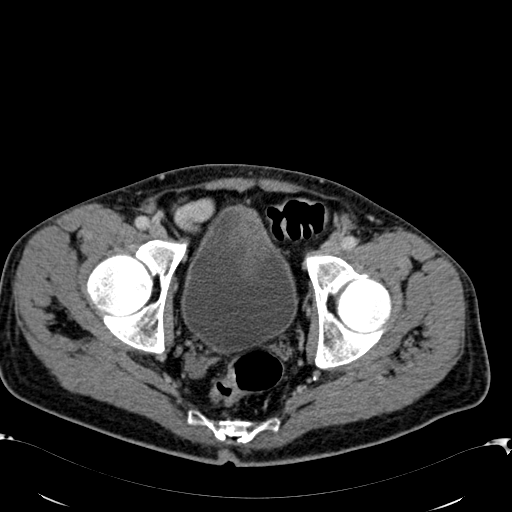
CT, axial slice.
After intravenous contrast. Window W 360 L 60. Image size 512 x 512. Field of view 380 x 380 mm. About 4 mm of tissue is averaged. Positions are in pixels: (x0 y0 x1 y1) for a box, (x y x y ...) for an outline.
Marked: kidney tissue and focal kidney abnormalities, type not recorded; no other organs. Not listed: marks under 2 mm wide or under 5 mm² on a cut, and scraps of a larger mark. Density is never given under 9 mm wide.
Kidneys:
This slice is roughly 9 cm below the level of the kidneys and shows no kidney.